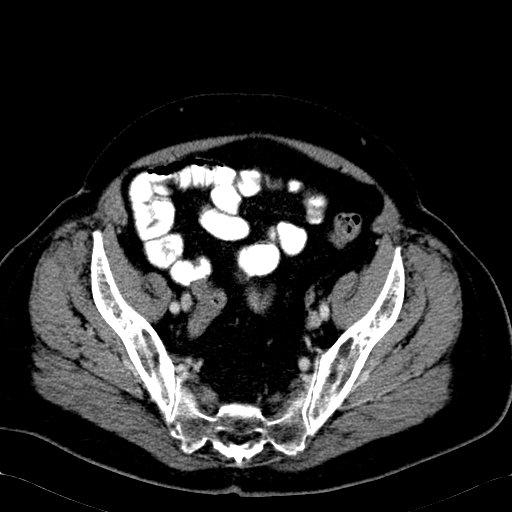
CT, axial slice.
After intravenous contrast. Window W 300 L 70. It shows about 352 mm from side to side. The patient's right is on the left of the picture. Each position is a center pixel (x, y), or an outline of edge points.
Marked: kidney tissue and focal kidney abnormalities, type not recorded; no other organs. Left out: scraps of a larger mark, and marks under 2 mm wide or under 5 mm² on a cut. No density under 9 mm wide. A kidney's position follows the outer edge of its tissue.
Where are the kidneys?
The slice lies below the level of the kidney, by about 10 cm; no kidney tissue is cut.
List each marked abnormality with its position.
None.